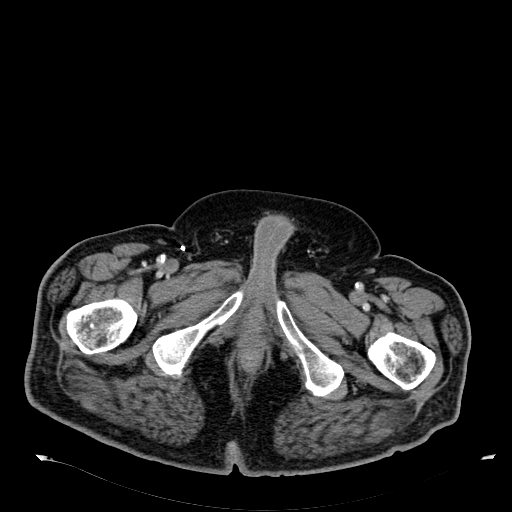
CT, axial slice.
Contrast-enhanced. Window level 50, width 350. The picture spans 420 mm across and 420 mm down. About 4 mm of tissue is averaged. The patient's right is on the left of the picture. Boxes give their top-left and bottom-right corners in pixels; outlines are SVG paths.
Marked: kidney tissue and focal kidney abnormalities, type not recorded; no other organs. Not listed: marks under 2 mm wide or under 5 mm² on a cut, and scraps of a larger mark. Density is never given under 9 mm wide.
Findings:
This slice is roughly 24 cm below the level of the kidneys and shows no kidney.